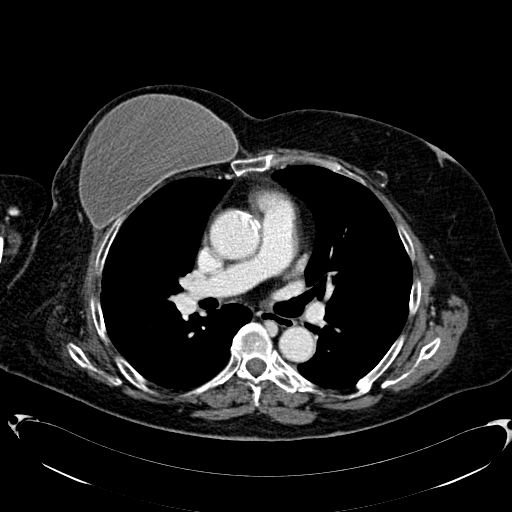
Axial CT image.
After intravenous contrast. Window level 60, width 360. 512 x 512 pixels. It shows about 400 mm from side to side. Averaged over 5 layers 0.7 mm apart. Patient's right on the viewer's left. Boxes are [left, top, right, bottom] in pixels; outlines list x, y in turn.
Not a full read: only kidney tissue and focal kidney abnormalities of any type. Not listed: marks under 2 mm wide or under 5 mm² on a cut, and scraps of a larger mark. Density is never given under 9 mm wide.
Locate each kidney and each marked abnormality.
No kidney is on this slice, which lies roughly 15 cm above the level of the kidneys.